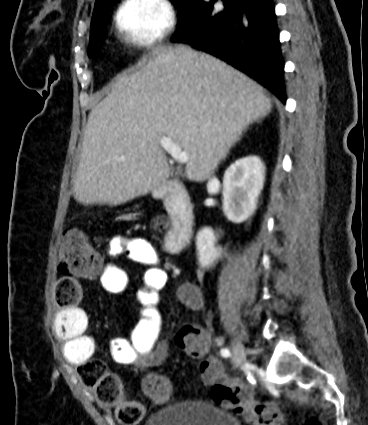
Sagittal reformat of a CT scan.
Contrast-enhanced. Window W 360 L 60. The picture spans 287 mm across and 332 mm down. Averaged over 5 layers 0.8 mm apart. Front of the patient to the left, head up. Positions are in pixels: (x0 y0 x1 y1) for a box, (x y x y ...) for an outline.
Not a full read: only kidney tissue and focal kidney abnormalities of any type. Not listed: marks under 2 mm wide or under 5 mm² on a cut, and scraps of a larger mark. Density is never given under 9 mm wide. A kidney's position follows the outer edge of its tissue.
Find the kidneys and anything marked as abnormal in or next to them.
Right kidney tissue: in two parts, outline (204 227 210 227 215 231 217 236 217 244 219 246 221 246 224 250 224 254 217 261 215 265 209 269 203 270 198 261 196 238 199 231) and outline (251 155 259 157 264 164 265 182 259 196 257 208 254 213 247 221 243 223 233 223 226 217 224 213 222 182 225 172 236 160).
No abnormality is recorded in the right kidney on this cut.